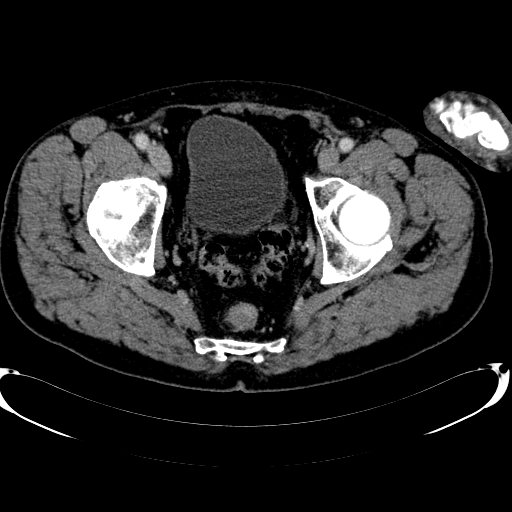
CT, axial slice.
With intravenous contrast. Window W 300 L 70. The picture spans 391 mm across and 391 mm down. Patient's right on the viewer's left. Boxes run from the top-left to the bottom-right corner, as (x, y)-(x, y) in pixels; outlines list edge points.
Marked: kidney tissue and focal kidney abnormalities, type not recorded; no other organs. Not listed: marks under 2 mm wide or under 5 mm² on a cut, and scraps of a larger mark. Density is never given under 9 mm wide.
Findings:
The slice lies below the level of the kidneys, by roughly 15 cm; no kidney tissue is cut.